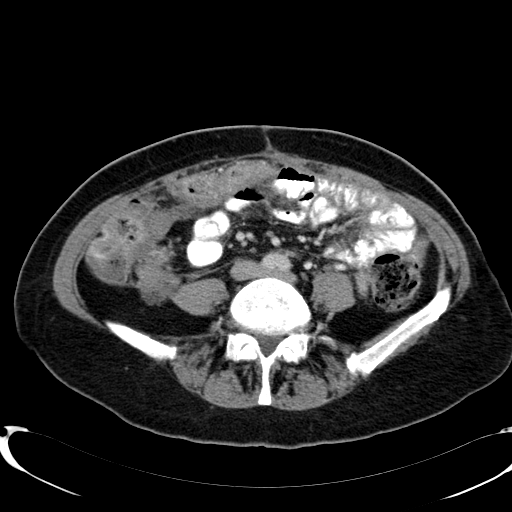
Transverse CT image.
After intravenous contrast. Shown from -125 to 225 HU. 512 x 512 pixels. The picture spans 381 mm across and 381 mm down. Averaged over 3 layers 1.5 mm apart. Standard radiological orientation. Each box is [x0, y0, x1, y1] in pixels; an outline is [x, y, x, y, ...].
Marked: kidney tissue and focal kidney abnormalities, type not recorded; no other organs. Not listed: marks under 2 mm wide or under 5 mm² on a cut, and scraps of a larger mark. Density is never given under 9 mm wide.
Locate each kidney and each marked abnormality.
The slice lies below the level of the kidneys, by less than 3 cm; no kidney tissue is cut.